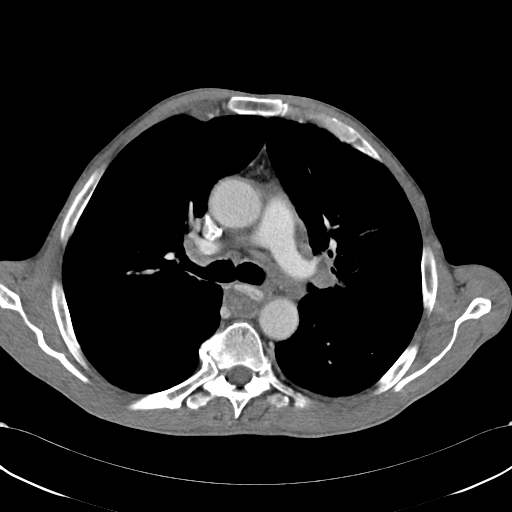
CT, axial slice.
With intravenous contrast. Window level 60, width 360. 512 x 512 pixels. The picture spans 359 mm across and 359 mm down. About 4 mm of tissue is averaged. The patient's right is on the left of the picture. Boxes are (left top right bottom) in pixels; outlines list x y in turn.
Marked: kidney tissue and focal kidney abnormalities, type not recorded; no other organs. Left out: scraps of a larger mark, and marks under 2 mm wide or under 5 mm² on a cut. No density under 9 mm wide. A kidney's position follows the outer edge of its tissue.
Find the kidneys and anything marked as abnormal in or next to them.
The slice lies above the level of the kidney, by about 21 cm; no kidney tissue is cut.